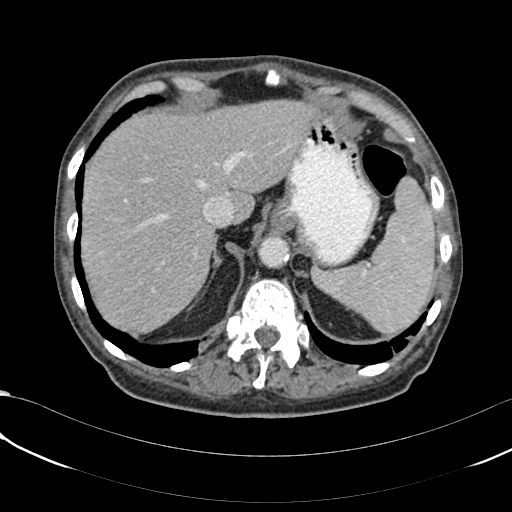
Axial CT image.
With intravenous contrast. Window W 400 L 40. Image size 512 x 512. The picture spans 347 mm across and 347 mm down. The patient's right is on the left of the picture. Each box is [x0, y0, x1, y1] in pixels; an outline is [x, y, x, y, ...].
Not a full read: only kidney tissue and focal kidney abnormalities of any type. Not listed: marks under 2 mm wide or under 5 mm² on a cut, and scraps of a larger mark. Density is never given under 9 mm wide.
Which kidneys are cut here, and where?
This slice is less than 3 cm above the level of the kidneys and shows no kidney.
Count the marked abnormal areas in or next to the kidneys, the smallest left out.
None.